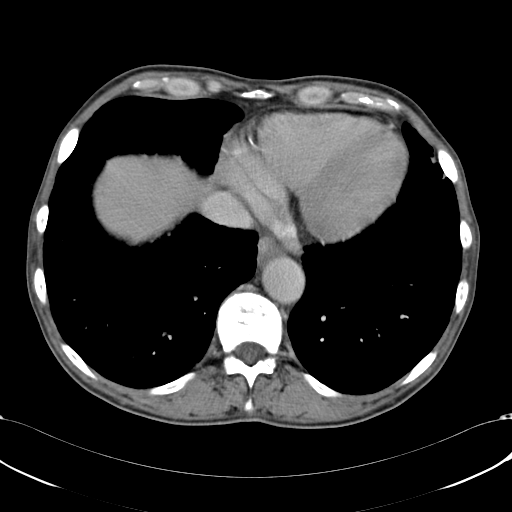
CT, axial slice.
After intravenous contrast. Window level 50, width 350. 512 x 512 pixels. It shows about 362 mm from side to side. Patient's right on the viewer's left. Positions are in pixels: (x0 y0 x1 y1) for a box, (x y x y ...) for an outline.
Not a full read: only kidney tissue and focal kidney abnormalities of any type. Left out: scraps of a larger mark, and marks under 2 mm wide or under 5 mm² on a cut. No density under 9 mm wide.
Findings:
This slice is about 4 cm above the level of the kidneys and shows no kidney.